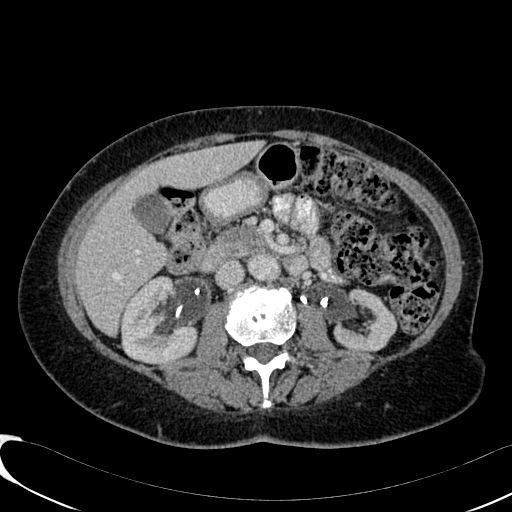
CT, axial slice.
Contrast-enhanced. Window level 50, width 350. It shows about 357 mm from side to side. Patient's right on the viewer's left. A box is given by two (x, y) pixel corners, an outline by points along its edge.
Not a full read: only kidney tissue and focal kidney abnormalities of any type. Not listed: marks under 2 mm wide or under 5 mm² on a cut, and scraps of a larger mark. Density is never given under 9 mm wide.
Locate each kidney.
Right kidney tissue: (120, 275)-(198, 366), at the level of its mid portion. Left kidney tissue: (332, 287)-(399, 353); the slice crosses its mid portion.
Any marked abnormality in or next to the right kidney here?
No. No focal lesion is recorded in the right kidney on this cut.
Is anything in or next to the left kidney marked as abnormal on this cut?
No. The left kidney shows no marked focal lesion here.